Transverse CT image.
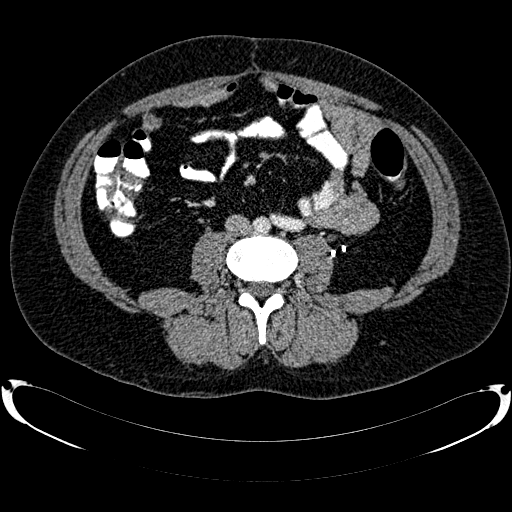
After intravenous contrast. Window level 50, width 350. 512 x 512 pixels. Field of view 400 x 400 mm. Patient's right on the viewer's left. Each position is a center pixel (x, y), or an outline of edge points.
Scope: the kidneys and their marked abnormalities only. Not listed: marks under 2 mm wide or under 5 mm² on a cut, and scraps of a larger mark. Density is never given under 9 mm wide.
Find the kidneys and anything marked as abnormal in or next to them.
The slice lies below the level of the kidneys, by less than 3 cm; no kidney tissue is cut.